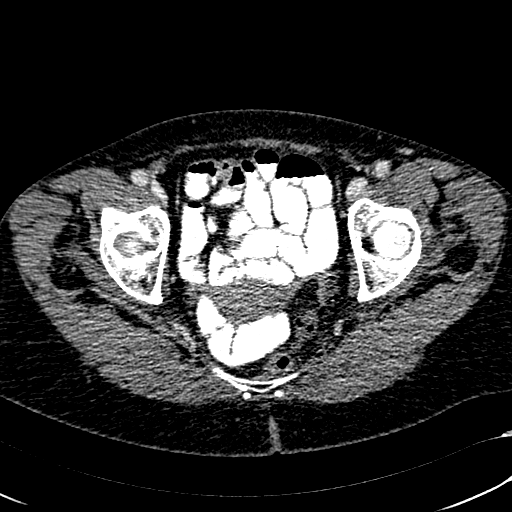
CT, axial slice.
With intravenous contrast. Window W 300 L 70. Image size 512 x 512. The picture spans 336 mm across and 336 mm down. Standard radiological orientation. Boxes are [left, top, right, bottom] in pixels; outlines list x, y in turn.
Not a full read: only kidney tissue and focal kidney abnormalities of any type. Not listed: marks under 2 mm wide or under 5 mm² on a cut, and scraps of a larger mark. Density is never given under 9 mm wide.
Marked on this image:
The slice lies below the level of the kidneys, by roughly 14 cm; no kidney tissue is cut.